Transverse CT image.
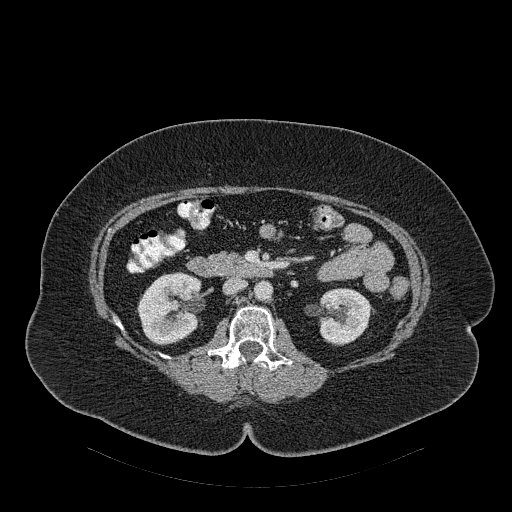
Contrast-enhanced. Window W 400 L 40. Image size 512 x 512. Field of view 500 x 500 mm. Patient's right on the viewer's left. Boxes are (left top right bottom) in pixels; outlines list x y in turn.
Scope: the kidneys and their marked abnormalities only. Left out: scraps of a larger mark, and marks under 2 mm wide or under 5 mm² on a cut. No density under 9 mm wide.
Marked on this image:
Right kidney (136 272 202 345), at the level of its middle third. The left renal parenchyma is at (319 287 373 346).
No abnormality is recorded in either kidney on this cut.